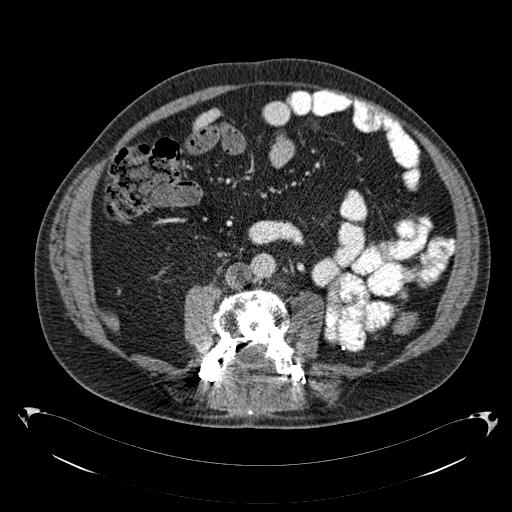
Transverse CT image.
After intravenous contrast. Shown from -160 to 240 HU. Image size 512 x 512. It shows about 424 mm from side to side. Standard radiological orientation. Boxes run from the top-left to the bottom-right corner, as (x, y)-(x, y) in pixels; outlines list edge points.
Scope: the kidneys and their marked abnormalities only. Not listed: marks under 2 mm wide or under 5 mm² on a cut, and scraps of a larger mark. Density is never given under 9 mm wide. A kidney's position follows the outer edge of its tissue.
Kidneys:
No kidney is on this slice, which lies less than 3 cm below the level of the kidney.